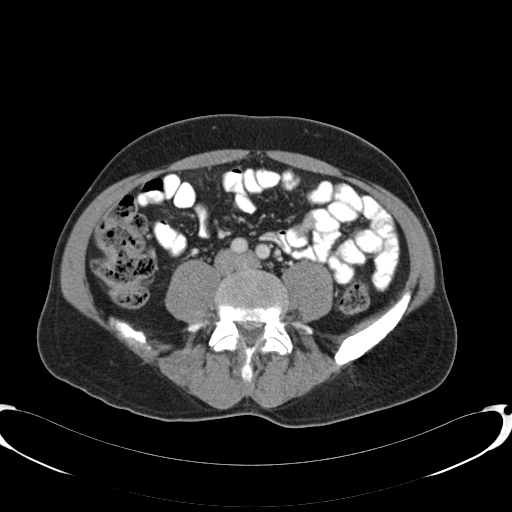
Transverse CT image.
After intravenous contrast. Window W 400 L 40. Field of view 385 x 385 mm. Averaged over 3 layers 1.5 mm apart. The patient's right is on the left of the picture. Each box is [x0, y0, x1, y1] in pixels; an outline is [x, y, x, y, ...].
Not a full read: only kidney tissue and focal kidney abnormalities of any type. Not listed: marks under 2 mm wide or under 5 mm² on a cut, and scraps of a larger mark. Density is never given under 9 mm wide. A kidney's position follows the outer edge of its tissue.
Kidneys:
No kidney is on this slice, which lies less than 3 cm below the level of the kidneys.